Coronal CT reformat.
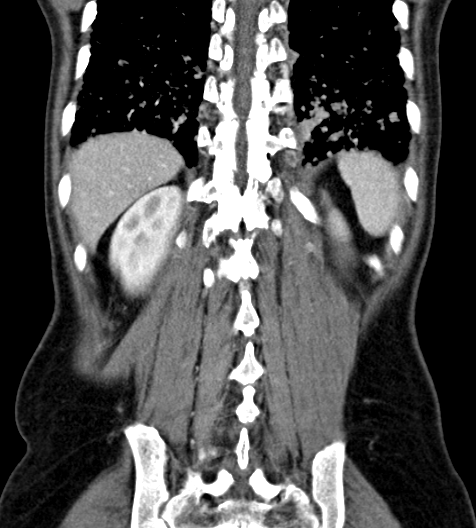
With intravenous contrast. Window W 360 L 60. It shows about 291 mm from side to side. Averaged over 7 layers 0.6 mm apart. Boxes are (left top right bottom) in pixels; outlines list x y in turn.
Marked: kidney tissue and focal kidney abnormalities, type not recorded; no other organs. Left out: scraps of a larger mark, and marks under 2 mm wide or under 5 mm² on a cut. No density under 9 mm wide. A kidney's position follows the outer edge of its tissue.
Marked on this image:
Right kidney tissue: outline (167 187 176 188 182 192 181 207 177 226 172 235 163 260 147 289 143 293 130 293 125 290 120 278 111 266 110 250 115 232 123 216 138 199 151 191). Left kidney tissue: outline (334 209 342 216 347 227 351 241 351 245 349 248 340 248 333 238 332 231 329 223 329 212).
No focal abnormality is marked in either kidney on this image.